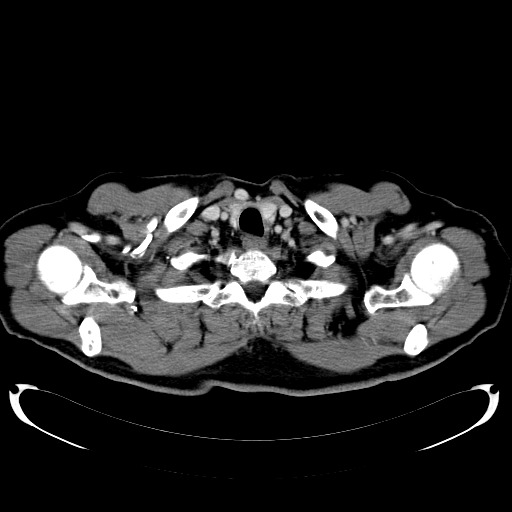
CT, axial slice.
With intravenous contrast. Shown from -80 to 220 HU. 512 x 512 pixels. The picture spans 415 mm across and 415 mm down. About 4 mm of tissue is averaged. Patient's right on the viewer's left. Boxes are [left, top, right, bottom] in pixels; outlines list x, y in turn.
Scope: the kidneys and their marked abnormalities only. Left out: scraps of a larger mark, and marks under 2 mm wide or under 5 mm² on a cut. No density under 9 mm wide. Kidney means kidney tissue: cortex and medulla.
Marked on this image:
No kidney is on this slice, which lies about 24 cm above the level of the kidneys.